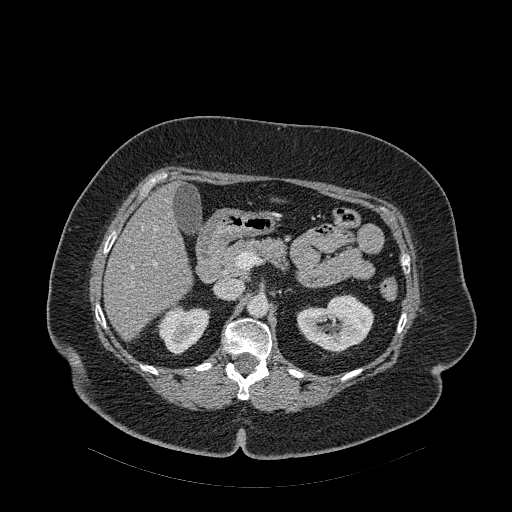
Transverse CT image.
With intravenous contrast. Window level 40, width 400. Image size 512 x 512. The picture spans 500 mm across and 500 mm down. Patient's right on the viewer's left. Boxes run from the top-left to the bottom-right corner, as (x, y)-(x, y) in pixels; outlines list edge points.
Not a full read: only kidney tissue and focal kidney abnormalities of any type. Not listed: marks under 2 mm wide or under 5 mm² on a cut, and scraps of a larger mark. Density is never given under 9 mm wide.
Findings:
Right kidney (158, 308)-(210, 355), cut through its upper pole. Left kidney tissue: (296, 295)-(375, 353).
No focal abnormality is marked in either kidney on this image.